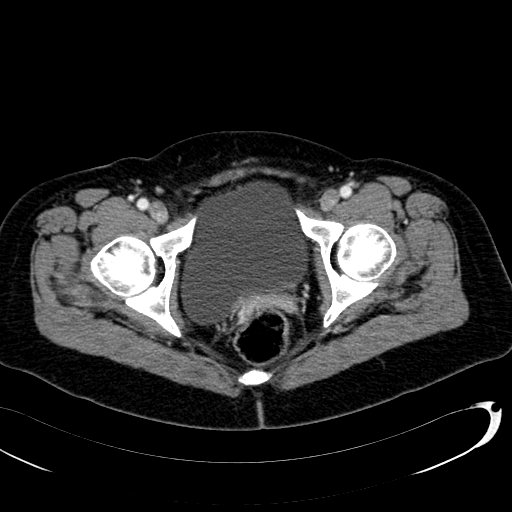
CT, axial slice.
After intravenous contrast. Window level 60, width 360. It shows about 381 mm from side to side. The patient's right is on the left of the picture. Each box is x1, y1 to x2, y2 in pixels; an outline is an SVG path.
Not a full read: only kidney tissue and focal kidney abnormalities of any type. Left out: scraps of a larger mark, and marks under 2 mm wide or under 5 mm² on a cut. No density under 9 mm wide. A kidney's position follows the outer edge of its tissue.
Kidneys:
The slice lies below the level of the kidneys, by roughly 15 cm; no kidney tissue is cut.